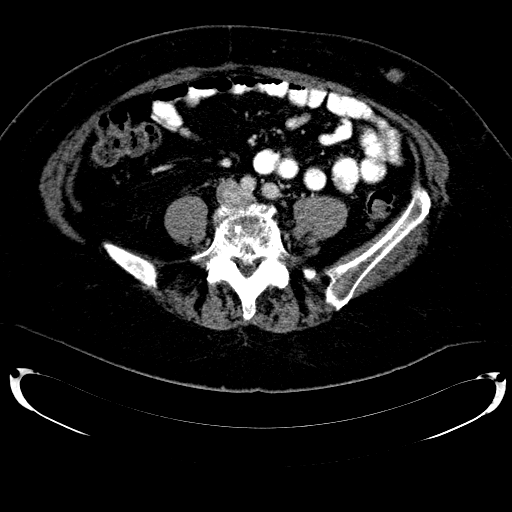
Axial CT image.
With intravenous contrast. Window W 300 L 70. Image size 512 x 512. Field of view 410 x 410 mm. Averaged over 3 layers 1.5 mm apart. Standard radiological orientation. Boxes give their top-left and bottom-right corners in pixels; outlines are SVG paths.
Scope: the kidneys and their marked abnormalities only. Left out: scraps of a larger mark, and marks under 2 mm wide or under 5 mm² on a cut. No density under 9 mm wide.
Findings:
This slice is less than 3 cm below the level of the kidney and shows no kidney.